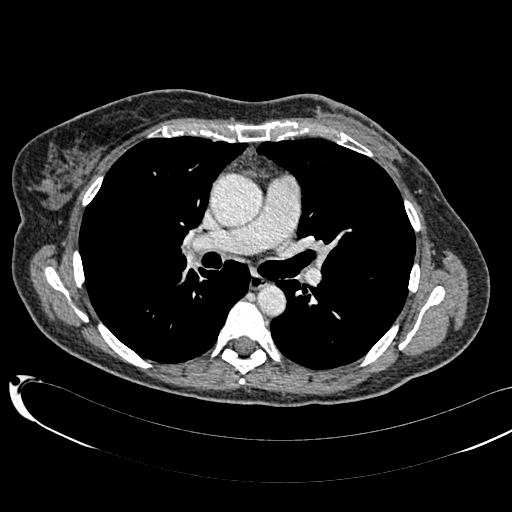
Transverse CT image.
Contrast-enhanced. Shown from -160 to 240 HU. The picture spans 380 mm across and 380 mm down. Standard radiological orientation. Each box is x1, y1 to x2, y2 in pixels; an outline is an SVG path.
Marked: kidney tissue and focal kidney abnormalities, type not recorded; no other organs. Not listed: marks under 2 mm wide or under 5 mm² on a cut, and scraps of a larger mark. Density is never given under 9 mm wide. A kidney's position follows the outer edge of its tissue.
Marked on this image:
No kidney is on this slice, which lies roughly 14 cm above the level of the kidneys.